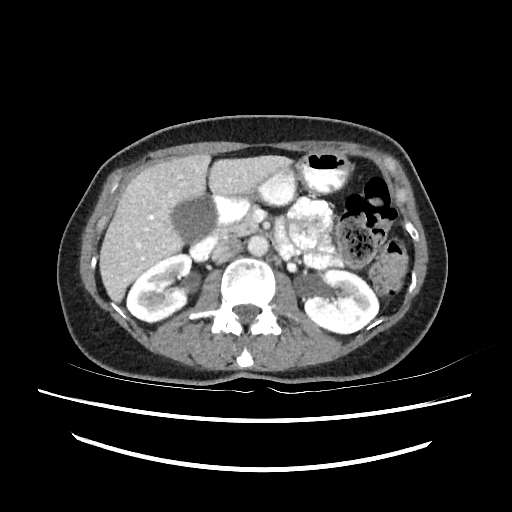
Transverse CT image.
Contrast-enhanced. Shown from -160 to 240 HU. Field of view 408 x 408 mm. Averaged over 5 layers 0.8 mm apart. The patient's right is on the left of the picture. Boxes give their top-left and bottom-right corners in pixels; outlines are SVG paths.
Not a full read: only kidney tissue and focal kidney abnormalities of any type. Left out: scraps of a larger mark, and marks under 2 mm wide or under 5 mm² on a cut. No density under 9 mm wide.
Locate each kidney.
The right renal parenchyma is at x1=125 y1=252 x2=194 y2=324; the slice crosses its middle third. Left kidney x1=303 y1=268 x2=381 y2=336, cut through its middle third.
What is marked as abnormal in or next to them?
No focal lesion is recorded in either kidney on this cut.